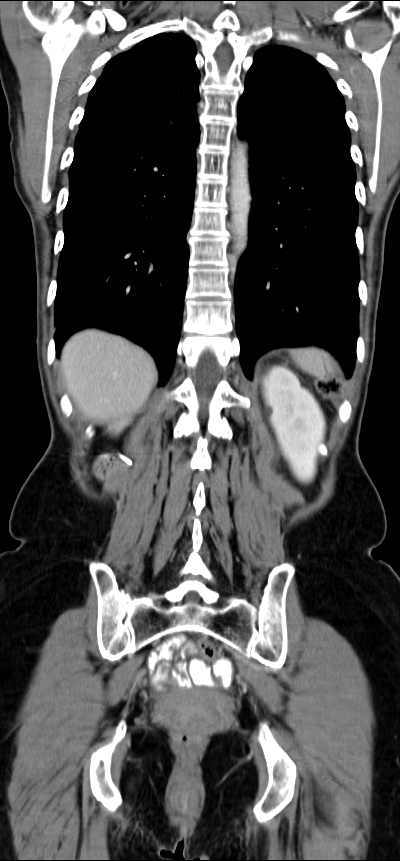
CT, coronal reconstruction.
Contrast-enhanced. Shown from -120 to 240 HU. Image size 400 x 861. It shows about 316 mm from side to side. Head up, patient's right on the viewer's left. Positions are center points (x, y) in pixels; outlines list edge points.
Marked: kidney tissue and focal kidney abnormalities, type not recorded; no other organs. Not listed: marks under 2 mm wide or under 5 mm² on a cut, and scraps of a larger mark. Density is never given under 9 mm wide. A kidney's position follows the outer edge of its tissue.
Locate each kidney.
The right kidney is not seen on this cut. Left kidney tissue: outline (277, 367) (289, 370) (294, 374) (294, 376) (298, 379) (299, 384) (307, 392) (310, 393) (318, 404) (323, 417) (324, 431) (323, 438) (320, 443) (318, 451) (316, 472) (312, 478) (305, 482) (302, 482) (298, 478) (273, 428) (273, 424) (271, 421) (273, 412) (268, 403) (268, 398) (266, 396) (267, 394) (265, 392) (264, 384) (269, 373).
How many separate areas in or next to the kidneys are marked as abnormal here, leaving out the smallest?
One.
The left kidney has a focal abnormality of 7 x 6 mm, medial part, at center (268, 411).